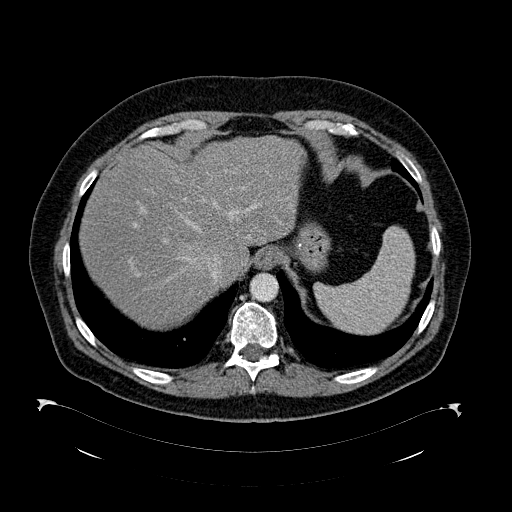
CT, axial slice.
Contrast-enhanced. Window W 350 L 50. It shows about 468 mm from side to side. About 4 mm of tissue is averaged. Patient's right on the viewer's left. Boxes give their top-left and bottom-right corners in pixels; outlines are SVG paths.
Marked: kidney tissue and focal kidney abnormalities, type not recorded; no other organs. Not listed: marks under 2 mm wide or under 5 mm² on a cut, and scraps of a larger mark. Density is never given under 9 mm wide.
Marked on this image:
No kidney is on this slice, which lies roughly 4 cm above the level of the kidneys.